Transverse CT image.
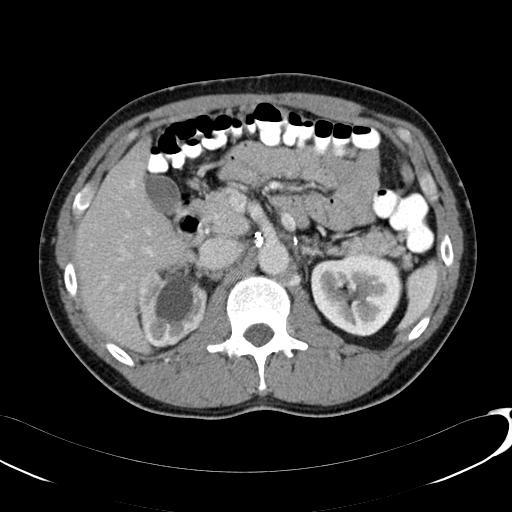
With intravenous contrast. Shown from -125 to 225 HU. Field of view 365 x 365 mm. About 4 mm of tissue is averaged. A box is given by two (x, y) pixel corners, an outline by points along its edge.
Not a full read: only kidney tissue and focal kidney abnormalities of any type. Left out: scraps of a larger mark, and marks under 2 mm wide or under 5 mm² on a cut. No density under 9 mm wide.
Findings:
Right kidney tissue: outline (151, 271) (156, 272) (159, 278) (164, 282) (163, 289) (160, 291) (159, 297) (157, 298) (157, 312) (161, 316) (170, 318) (172, 321) (179, 321) (184, 316) (185, 311) (191, 303) (192, 288) (197, 286) (200, 289) (202, 289) (206, 294) (206, 304) (202, 320) (199, 322) (194, 330) (189, 332) (185, 337) (181, 338) (175, 344) (167, 345) (165, 347) (153, 346) (154, 345) (151, 342) (146, 331) (144, 330) (143, 318) (140, 314) (140, 282) (142, 281) (144, 276) (149, 274); the slice crosses its upper pole. Left kidney tissue: outline (356, 254) (372, 255) (373, 257) (382, 258) (383, 260) (391, 262) (397, 268) (398, 275) (400, 276) (401, 281) (400, 299) (398, 300) (396, 309) (391, 314) (387, 323) (375, 334) (370, 335) (351, 334) (350, 332) (342, 330) (341, 328) (331, 323) (318, 309) (311, 289) (311, 276) (314, 268) (318, 264) (325, 261) (344, 260) (348, 255).
No focal abnormality is marked in either kidney on this image.